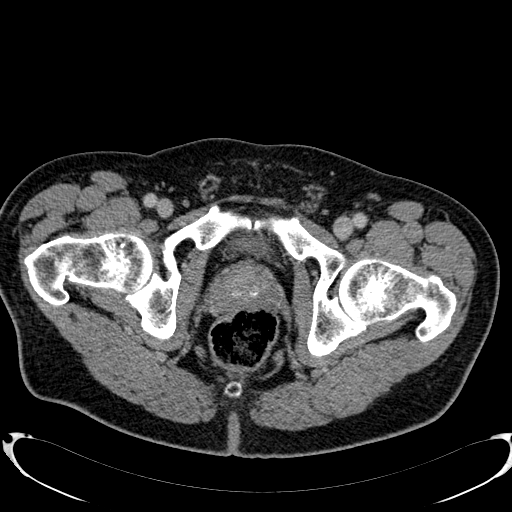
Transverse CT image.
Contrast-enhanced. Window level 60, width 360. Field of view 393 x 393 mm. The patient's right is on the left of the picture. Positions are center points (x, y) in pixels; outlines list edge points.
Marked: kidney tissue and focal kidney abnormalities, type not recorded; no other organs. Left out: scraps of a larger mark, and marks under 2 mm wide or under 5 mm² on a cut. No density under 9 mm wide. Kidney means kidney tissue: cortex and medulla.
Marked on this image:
The slice lies below the level of the kidneys, by about 18 cm; no kidney tissue is cut.